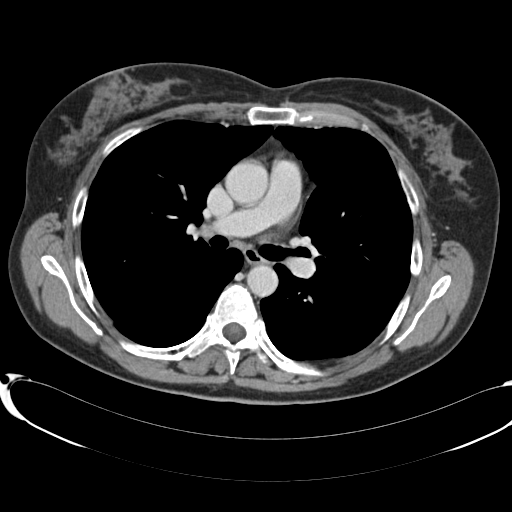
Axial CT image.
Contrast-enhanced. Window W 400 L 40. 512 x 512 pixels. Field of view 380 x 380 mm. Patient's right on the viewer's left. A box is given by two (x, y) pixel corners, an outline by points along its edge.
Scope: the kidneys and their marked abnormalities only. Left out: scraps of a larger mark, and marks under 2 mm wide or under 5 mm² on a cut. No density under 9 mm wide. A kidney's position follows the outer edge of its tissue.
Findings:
This slice is about 18 cm above the level of the kidneys and shows no kidney.